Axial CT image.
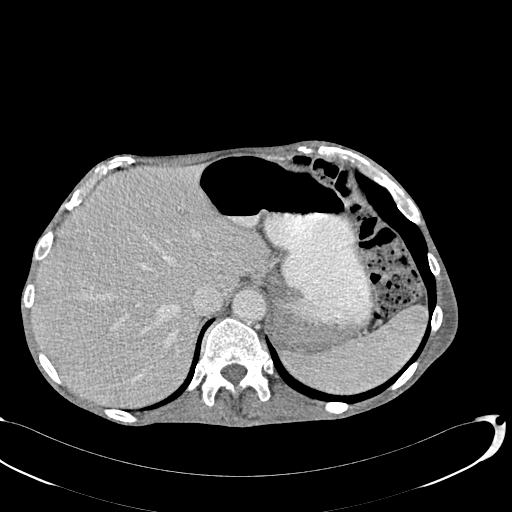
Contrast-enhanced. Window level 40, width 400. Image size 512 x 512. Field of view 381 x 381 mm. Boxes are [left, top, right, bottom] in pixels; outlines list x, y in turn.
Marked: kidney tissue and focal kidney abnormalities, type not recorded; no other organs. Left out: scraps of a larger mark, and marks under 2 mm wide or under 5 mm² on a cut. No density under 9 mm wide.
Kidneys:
This slice is about 6 cm above the level of the kidney and shows no kidney.